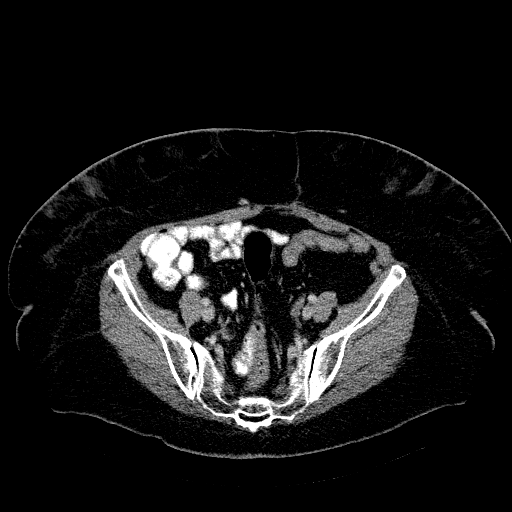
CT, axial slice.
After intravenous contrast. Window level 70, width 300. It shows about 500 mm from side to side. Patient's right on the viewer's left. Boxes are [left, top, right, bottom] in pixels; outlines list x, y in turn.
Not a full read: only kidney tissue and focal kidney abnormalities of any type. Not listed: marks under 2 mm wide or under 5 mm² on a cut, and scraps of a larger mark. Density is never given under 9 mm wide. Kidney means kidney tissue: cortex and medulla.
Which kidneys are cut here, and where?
No kidney is on this slice, which lies about 12 cm below the level of the kidneys.
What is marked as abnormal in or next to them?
None.